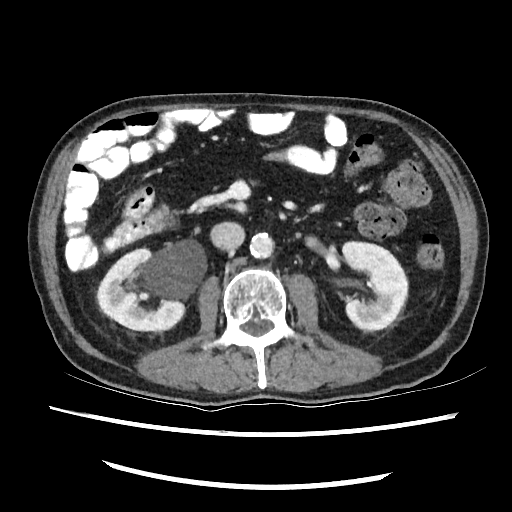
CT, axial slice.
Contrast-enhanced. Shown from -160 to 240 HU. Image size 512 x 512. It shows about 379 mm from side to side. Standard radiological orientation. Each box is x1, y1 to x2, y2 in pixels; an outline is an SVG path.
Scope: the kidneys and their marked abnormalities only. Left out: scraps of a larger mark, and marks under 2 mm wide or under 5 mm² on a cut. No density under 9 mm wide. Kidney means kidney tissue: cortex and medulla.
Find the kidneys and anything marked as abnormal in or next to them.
Right kidney tissue: outline M136 249L149 250L151 253V258L149 259V261L141 263L138 267H136L131 276L122 282V285L128 293H134L136 297V304L138 305V307L146 309L147 311H156L163 304L168 303L169 301H172L173 303L177 301L178 303L182 304V306L184 307V315L173 327L169 328L168 330L132 331L130 328L122 326L121 324L115 322L101 311L99 300L97 299V292L99 290L101 281L107 275L109 269L120 258H122L124 255L128 253H131Z, at the level of its middle third. Left kidney tissue: outline M352 241L375 244L377 246L382 247L383 249L388 250L403 267L405 276L407 277L408 295L404 307L401 309L399 315L394 320V322L390 326L383 328L382 330H362L361 328L355 326L351 322L350 318L347 316V301L358 300L368 304L372 301H375L377 298L376 293L369 286L370 275L365 270H359L356 267L350 265L344 258L343 245L346 242Z, at the level of its middle third.
No focal abnormality is recorded in either kidney on this cut.